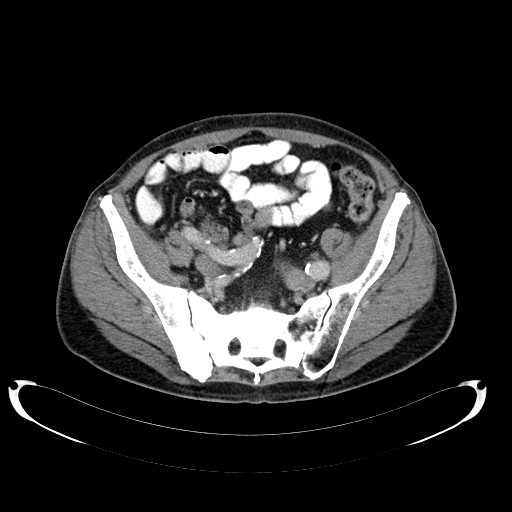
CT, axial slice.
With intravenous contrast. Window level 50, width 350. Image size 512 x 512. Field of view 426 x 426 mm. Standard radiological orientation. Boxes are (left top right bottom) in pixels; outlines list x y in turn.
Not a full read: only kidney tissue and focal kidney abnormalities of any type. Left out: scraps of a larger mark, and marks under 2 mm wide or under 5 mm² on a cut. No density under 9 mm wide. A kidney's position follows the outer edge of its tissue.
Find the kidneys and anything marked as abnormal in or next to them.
No kidney is on this slice, which lies roughly 8 cm below the level of the kidneys.